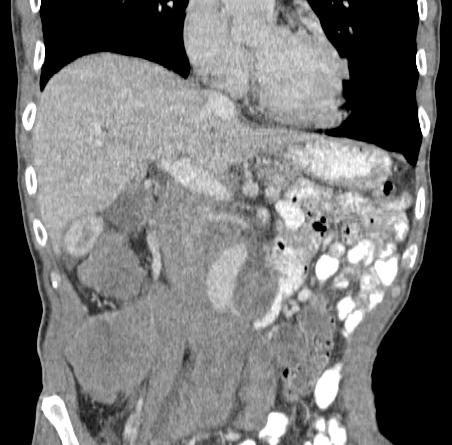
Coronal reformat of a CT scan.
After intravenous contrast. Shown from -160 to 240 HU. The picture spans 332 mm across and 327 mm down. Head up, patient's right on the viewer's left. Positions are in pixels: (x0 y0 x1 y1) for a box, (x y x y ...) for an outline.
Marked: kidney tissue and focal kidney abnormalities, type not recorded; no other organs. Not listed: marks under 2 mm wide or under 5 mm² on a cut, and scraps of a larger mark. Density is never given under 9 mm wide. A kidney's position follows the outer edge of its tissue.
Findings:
The right renal parenchyma is at (60 208 106 265). No left kidney on this image.
The right kidney shows no marked focal lesion here.